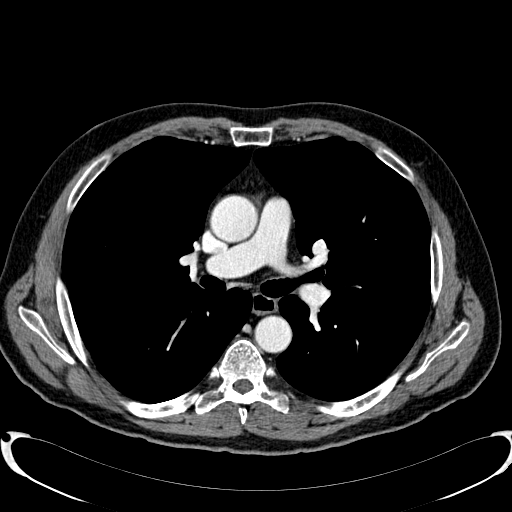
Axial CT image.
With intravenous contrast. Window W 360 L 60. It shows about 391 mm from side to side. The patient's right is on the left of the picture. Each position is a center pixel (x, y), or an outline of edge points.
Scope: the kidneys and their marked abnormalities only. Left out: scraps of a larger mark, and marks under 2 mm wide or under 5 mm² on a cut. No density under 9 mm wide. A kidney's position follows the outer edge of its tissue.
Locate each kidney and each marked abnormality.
This slice is roughly 18 cm above the level of the kidney and shows no kidney.